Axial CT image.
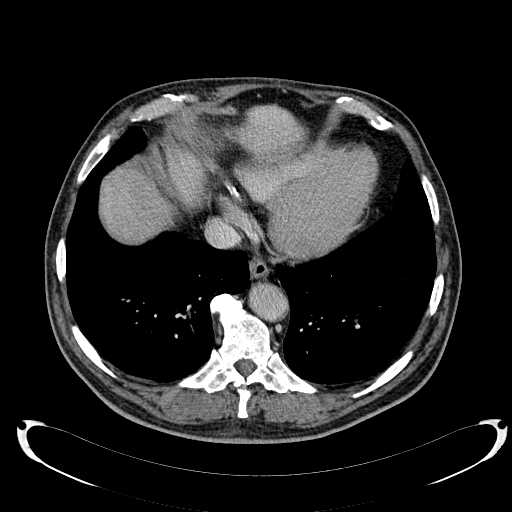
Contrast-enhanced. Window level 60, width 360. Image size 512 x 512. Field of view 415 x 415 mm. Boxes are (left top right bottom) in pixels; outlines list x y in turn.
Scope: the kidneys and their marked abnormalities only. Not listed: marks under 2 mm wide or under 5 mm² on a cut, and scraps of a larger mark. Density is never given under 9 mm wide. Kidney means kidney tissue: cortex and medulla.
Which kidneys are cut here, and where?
No kidney is on this slice, which lies about 9 cm above the level of the kidneys.
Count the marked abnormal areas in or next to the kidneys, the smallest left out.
None.